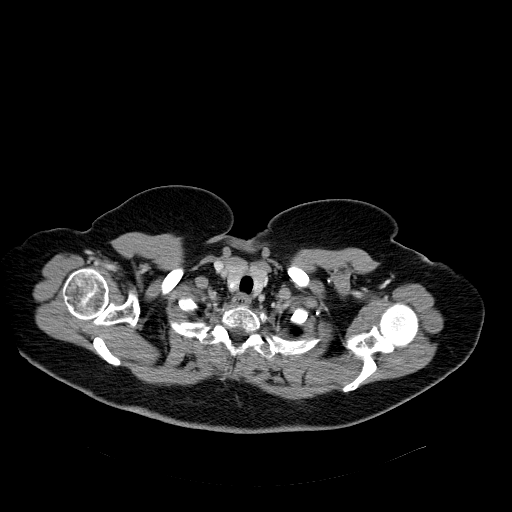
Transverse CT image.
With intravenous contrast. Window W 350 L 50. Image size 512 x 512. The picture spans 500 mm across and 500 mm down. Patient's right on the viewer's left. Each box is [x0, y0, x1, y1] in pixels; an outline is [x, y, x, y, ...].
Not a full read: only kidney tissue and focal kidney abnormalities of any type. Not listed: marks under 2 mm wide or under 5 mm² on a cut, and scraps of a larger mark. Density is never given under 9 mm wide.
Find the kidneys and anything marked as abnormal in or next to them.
The slice lies above the level of the kidneys, by about 24 cm; no kidney tissue is cut.